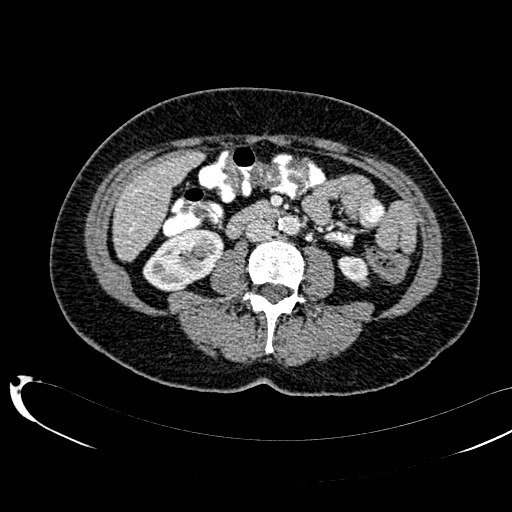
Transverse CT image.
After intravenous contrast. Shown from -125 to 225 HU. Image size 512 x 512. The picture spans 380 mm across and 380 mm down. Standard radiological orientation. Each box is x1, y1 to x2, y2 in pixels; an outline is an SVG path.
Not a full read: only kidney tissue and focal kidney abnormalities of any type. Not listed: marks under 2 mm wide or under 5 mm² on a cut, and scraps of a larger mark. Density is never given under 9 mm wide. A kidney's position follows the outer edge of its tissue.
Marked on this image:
Right kidney tissue: outline M192 231H210V233L216 234L223 244L221 256L208 275L200 279L193 280L183 288L175 290L164 289L150 283L144 275V269L151 257L167 242L181 234Z, cut through its lower third. Left kidney tissue: outline M344 258H357L366 263L367 265V277L365 283H359L351 280L344 274L339 266L340 261Z; the slice crosses its lower third.
No focal lesion is recorded in either kidney on this cut.